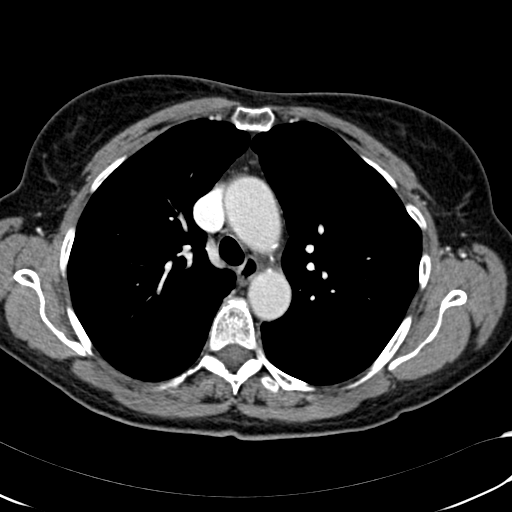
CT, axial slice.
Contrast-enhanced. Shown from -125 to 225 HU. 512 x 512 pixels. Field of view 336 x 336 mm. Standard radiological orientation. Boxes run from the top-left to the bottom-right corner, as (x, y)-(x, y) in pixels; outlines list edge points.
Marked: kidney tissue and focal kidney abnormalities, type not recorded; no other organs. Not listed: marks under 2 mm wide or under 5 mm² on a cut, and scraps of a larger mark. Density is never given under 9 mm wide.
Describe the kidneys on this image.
This slice is about 18 cm above the level of the kidneys and shows no kidney.